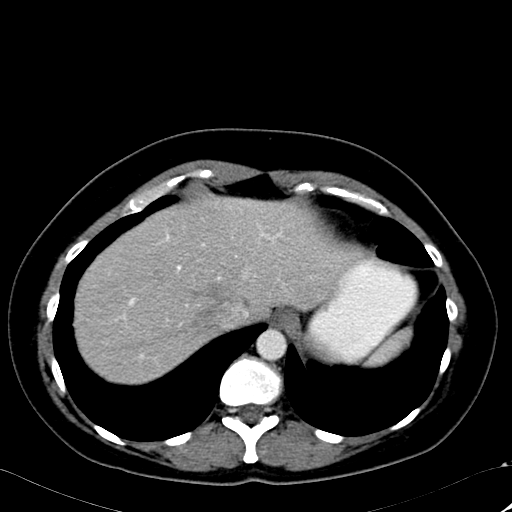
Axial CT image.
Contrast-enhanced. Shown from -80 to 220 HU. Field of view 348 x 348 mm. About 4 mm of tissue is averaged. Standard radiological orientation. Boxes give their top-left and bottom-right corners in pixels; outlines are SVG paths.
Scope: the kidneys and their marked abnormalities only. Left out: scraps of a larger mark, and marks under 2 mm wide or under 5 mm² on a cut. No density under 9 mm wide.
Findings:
This slice is less than 3 cm above the level of the kidneys and shows no kidney.